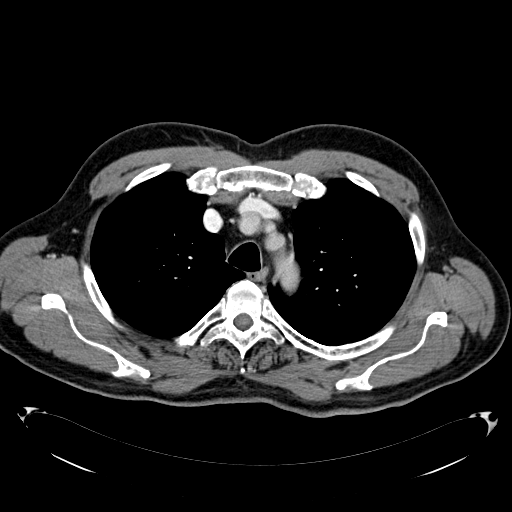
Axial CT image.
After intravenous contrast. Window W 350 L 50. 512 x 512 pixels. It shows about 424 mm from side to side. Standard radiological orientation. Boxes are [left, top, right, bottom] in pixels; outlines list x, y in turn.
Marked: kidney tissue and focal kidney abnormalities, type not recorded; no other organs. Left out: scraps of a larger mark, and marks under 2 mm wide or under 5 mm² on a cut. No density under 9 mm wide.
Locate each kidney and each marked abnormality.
This slice is about 22 cm above the level of the kidney and shows no kidney.